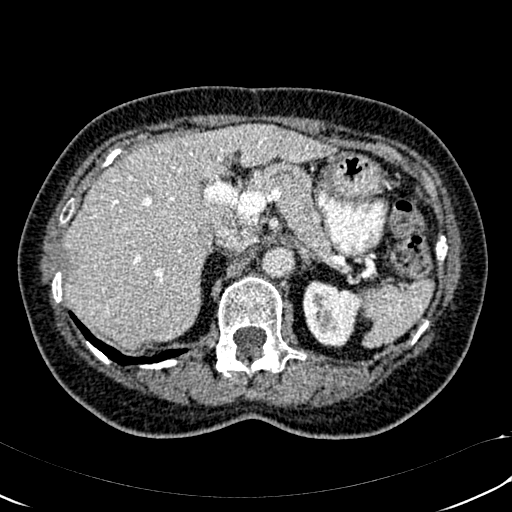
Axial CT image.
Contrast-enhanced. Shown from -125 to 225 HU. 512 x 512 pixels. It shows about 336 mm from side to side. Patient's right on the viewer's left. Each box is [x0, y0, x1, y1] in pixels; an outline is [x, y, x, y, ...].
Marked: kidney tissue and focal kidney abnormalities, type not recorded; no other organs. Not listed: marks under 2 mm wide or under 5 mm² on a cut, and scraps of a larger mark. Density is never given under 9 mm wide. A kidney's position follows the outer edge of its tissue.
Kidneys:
This cut lies at the very end of the right kidney. Left kidney [301, 280, 362, 349], at the level of its upper pole.
No abnormality is recorded in the left kidney on this cut.